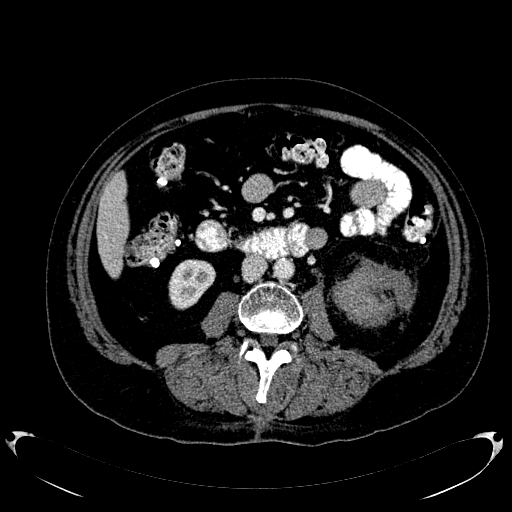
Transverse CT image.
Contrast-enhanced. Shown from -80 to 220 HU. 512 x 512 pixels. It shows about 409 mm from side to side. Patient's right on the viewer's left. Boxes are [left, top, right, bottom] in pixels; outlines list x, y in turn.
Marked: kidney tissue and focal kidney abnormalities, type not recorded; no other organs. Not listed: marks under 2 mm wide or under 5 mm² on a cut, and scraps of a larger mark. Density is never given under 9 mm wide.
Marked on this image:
Right kidney tissue: [167, 257, 219, 312]; the slice crosses its lower pole. No left kidney tissue is outlined on this cut, only the focal abnormality.
- Focal abnormality of the left kidney, 65 mm, outline [364, 259, 371, 260, 377, 264, 380, 264, 393, 270, 403, 272, 408, 277, 413, 289, 414, 302, 410, 308, 403, 308, 398, 301, 394, 301, 393, 302, 395, 307, 382, 323, 375, 326, 364, 325, 351, 318, 342, 307, 333, 300, 334, 286, 338, 283, 342, 283, 353, 274, 358, 268, 359, 264]; mean about 50 HU.
The right kidney shows no marked focal abnormality here.